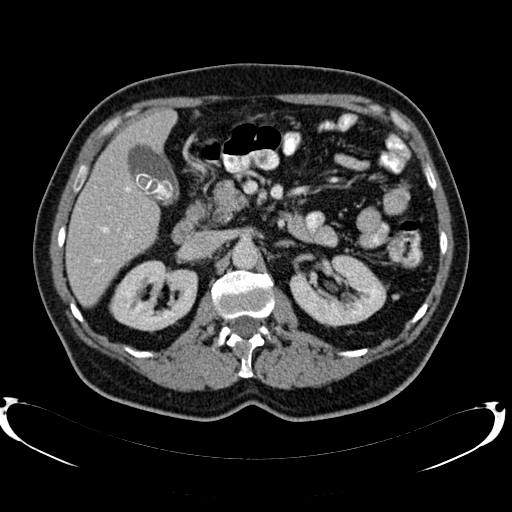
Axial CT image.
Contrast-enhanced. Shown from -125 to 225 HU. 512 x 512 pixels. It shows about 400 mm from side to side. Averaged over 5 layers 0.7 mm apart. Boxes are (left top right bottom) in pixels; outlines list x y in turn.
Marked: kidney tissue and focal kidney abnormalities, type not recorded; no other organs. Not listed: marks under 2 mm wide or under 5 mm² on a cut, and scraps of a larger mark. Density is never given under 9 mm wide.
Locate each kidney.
The right renal parenchyma is at (109 259 199 333). Left kidney (288 254 388 328), at the level of its interpolar region.
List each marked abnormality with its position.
The right kidney shows no marked lesion here.